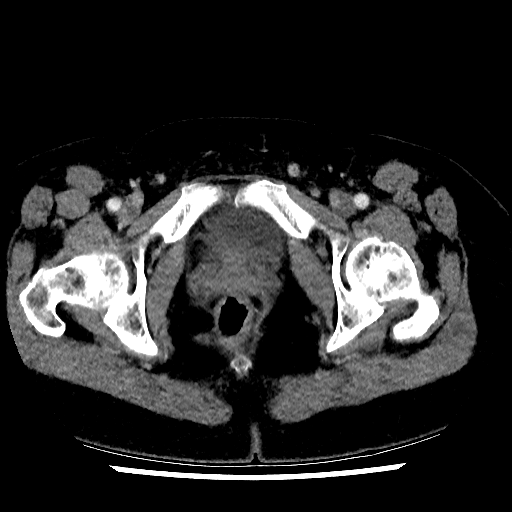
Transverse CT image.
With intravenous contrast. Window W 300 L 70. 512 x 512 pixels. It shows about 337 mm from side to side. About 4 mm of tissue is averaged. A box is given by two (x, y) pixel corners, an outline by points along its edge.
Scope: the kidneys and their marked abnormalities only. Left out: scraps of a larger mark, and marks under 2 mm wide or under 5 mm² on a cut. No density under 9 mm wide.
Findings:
This slice is roughly 19 cm below the level of the kidneys and shows no kidney.